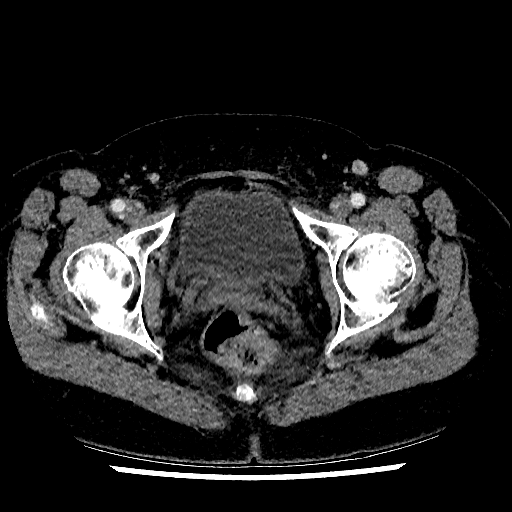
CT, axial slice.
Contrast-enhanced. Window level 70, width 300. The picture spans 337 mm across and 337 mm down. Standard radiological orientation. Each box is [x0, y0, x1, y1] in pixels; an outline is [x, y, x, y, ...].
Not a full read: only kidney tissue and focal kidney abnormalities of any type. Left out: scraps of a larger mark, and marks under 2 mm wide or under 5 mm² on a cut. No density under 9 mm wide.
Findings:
No kidney is on this slice, which lies roughly 18 cm below the level of the kidneys.